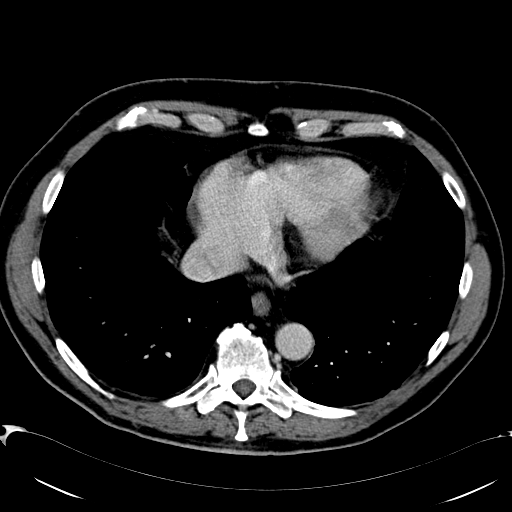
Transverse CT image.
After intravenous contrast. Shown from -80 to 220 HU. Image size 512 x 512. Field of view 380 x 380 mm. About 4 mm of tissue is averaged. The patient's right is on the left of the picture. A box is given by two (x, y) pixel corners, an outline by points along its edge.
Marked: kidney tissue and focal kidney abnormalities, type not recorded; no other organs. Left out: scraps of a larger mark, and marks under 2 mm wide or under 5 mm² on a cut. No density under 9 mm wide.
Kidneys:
The slice lies above the level of the kidney, by about 7 cm; no kidney tissue is cut.